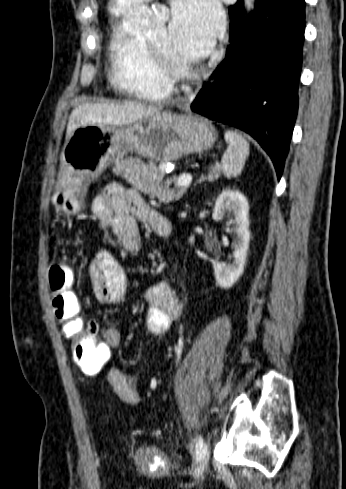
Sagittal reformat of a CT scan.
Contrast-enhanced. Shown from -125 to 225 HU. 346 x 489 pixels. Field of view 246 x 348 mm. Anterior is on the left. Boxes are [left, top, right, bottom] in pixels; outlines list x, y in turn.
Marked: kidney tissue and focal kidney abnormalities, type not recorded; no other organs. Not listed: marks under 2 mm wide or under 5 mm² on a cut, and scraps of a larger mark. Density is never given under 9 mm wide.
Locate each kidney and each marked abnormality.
The left renal parenchyma is at [210, 186, 252, 289].
The left kidney shows no marked abnormality here.